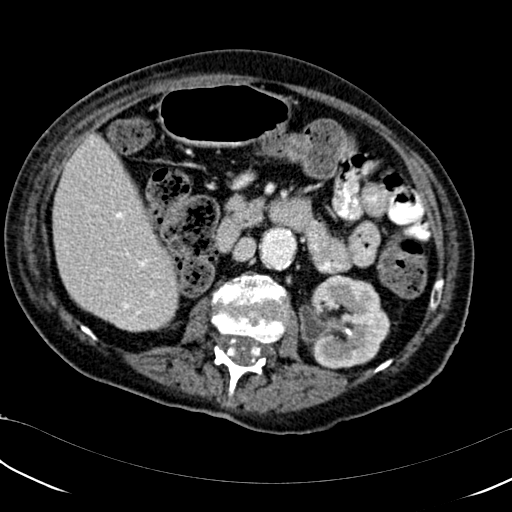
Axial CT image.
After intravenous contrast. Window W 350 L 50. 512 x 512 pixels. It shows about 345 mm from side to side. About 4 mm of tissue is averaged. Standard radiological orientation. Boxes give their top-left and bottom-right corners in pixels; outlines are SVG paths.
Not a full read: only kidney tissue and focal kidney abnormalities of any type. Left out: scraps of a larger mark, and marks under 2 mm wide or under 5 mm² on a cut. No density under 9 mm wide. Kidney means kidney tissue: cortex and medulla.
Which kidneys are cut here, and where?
The right renal fossa holds no kidney. Left kidney tissue: x1=311 y1=273 x2=392 y2=371.
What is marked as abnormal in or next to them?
The left kidney shows no marked focal lesion here.